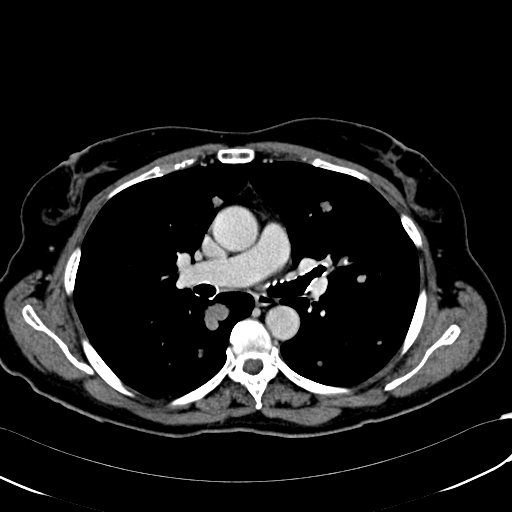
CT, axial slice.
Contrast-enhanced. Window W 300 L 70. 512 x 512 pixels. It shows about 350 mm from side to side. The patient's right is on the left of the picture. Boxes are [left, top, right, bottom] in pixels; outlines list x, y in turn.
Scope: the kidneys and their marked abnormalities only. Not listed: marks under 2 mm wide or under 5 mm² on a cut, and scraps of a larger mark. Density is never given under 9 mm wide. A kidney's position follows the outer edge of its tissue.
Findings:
The slice lies above the level of the kidneys, by about 16 cm; no kidney tissue is cut.